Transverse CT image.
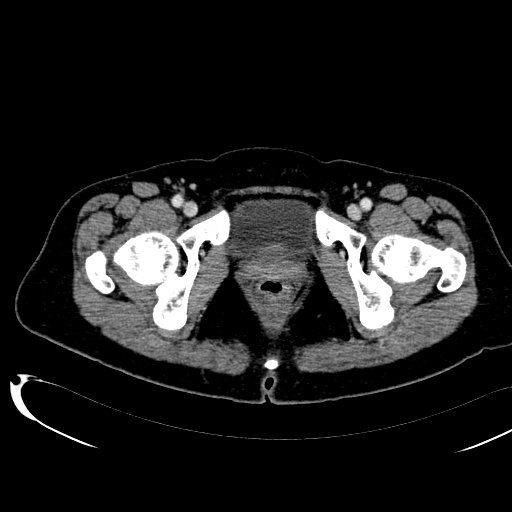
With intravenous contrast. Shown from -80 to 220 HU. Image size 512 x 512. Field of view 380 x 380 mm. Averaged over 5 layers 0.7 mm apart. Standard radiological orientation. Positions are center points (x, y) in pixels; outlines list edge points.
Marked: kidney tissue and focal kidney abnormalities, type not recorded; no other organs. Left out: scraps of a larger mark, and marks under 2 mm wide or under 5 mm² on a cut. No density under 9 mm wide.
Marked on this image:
This slice is roughly 18 cm below the level of the kidneys and shows no kidney.